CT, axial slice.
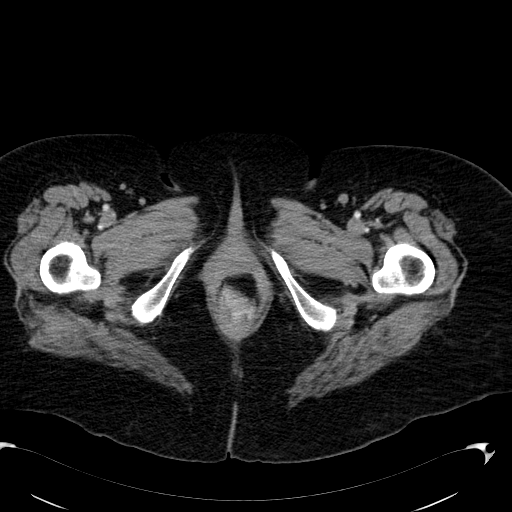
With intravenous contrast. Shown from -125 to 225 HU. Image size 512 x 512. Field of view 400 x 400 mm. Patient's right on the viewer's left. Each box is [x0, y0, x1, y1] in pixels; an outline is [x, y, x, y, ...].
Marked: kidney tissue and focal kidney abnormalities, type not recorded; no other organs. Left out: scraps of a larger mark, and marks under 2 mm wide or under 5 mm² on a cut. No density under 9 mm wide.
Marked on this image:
No kidney is on this slice, which lies about 24 cm below the level of the kidneys.